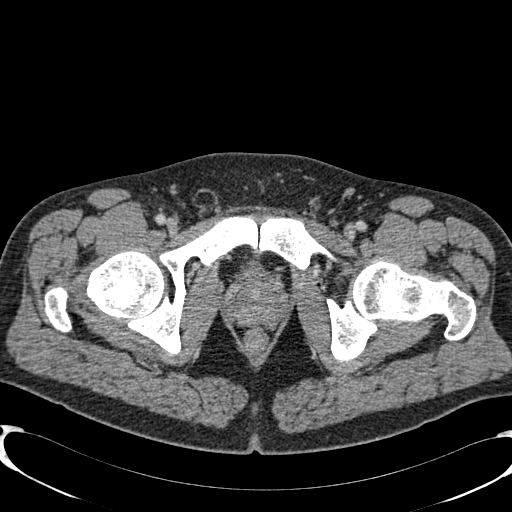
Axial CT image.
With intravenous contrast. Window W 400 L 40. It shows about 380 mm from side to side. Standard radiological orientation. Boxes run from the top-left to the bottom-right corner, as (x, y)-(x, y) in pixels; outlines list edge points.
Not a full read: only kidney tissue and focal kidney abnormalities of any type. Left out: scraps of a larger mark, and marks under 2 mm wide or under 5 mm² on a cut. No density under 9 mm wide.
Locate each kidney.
The slice lies below the level of the kidneys, by about 23 cm; no kidney tissue is cut.
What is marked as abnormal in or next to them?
None.